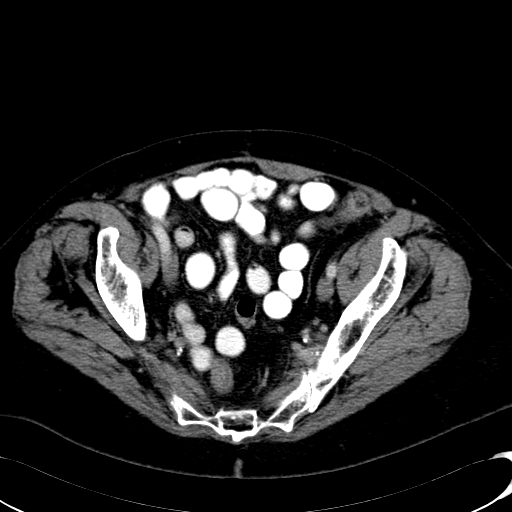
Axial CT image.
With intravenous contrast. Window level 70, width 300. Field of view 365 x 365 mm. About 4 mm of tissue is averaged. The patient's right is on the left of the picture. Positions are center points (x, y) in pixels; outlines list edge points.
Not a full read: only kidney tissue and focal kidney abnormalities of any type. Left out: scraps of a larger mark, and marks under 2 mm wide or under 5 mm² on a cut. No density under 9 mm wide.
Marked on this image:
No kidney is on this slice, which lies about 9 cm below the level of the kidneys.